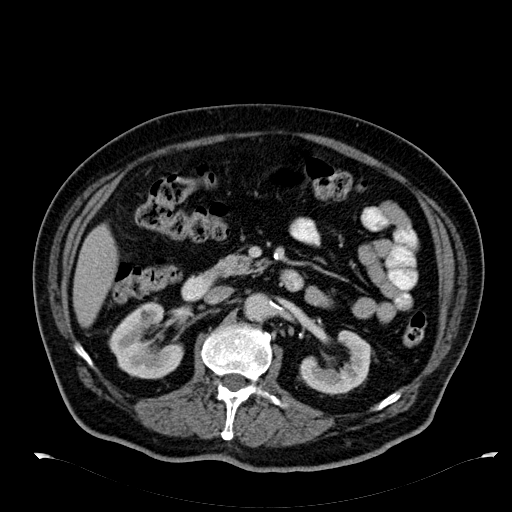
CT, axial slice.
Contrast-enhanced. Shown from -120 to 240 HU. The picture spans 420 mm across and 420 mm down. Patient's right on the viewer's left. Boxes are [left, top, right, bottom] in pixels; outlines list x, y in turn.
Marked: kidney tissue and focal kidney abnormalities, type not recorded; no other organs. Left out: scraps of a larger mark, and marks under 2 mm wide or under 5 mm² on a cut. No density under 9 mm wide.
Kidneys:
Right kidney tissue: outline [149, 302, 154, 302, 163, 308, 163, 317, 160, 323, 157, 325, 153, 325, 145, 331, 143, 334, 143, 338, 141, 339, 146, 341, 149, 346, 155, 350, 161, 350, 163, 347, 168, 345, 182, 345, 183, 356, 178, 367, 174, 371, 164, 375, 161, 378, 142, 379, 139, 377, 133, 377, 131, 374, 123, 371, 119, 367, 118, 359, 113, 354, 110, 341, 112, 334, 118, 325, 130, 313], cut through its mid portion. Left kidney tissue: outline [341, 330, 349, 330, 350, 332, 357, 334, 371, 346, 371, 364, 369, 365, 367, 378, 363, 381, 362, 384, 357, 386, 356, 388, 344, 394, 325, 394, 321, 391, 311, 388, 305, 382, 302, 378, 300, 366, 305, 358, 312, 357, 315, 358, 320, 368, 335, 369, 336, 371, 338, 371, 339, 368, 342, 367, 350, 359, 349, 350, 344, 345, 340, 344, 338, 341, 338, 335], cut through its mid portion.
The right kidney has a focal abnormality of 8 mm, anterior part, at [140, 309, 151, 320].